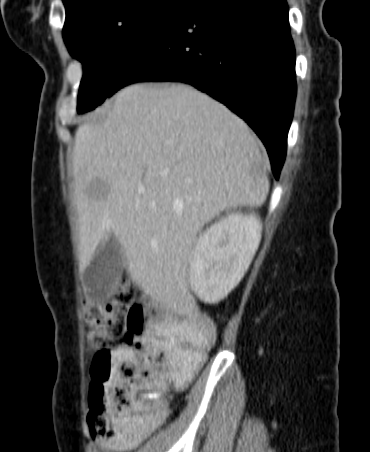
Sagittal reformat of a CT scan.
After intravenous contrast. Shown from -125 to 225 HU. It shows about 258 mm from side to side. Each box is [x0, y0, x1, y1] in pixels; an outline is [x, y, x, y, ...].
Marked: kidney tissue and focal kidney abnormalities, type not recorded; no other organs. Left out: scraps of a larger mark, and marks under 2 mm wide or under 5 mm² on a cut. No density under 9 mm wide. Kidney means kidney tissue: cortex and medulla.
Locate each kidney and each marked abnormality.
The right renal parenchyma is at [187, 211, 264, 307].
The right kidney shows no marked focal lesion here.